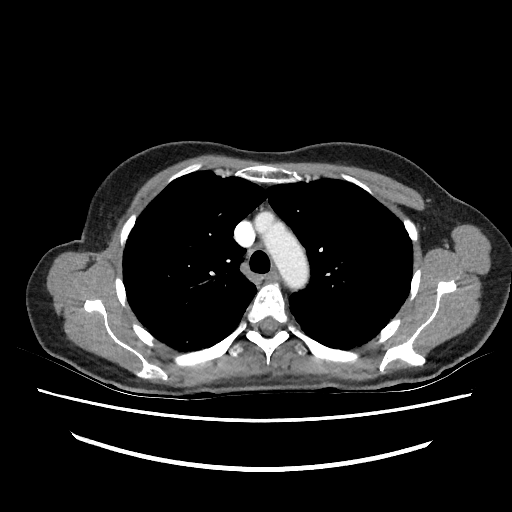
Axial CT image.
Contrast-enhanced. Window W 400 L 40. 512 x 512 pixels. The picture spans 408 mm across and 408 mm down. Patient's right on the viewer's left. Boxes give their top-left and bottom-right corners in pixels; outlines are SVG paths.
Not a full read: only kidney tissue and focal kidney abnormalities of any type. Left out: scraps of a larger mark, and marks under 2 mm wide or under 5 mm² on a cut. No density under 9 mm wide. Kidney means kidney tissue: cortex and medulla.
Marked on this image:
This slice is roughly 19 cm above the level of the kidneys and shows no kidney.